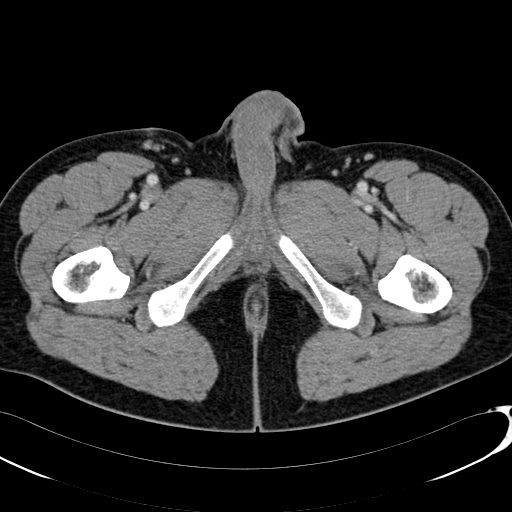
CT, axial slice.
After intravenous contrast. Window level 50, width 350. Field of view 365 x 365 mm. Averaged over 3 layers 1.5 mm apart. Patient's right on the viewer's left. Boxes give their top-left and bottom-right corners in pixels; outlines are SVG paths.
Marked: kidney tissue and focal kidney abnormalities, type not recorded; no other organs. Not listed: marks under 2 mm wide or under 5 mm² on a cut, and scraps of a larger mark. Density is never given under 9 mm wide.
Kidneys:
No kidney is on this slice, which lies roughly 25 cm below the level of the kidneys.